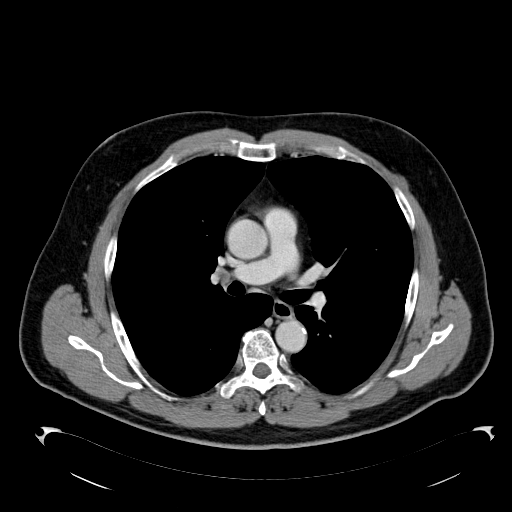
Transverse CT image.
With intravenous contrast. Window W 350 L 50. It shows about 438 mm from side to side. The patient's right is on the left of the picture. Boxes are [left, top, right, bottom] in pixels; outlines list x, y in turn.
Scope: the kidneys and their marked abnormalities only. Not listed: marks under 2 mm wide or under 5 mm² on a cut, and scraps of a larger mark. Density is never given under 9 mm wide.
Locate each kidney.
No kidney is on this slice, which lies about 16 cm above the level of the kidneys.
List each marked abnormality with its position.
None.